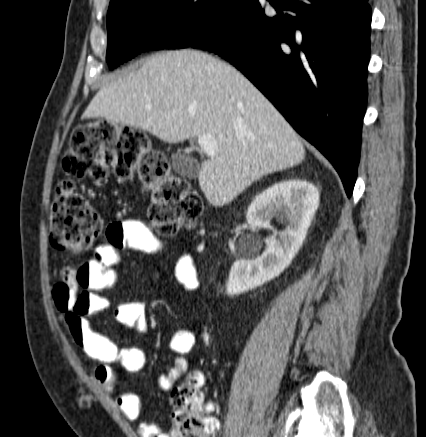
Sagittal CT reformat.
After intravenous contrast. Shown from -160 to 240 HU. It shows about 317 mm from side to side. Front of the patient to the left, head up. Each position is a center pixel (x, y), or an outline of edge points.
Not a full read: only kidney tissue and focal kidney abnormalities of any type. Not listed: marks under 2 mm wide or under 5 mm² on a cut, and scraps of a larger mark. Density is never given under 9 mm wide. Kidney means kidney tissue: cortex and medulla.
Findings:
Right kidney tissue: outline (284, 179) (305, 179) (308, 183) (312, 184) (319, 192) (319, 207) (313, 217) (312, 224) (309, 227) (303, 245) (291, 264) (277, 278) (274, 278) (270, 282) (267, 282) (254, 290) (250, 290) (244, 294) (236, 294) (232, 296) (227, 294) (226, 284) (227, 279) (229, 277) (230, 268) (233, 265) (233, 262) (238, 258) (244, 258) (246, 260) (253, 260) (257, 258) (265, 251) (268, 246) (268, 242) (273, 234) (283, 230) (287, 226) (287, 219) (284, 216) (282, 216) (280, 218) (273, 218) (270, 221) (268, 228) (260, 229) (253, 228) (250, 226) (248, 224) (248, 219) (246, 217) (246, 212) (249, 209) (250, 204) (257, 196) (271, 187) (273, 184) (280, 183).
The right kidney shows no marked focal lesion here.